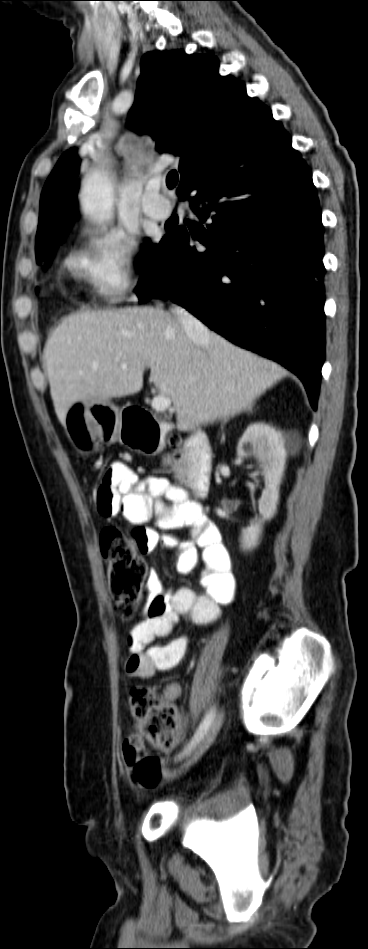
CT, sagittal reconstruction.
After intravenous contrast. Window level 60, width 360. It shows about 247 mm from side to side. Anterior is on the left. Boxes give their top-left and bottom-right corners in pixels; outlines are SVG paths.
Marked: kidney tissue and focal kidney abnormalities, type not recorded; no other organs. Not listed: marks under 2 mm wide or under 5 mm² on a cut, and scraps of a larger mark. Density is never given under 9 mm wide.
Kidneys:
Right kidney tissue: outline M258 422L271 424L278 430L281 429L283 431L287 459L283 470L275 513L273 517L263 525L260 539L257 545L254 547H245L242 544L241 531L246 529L252 521H258L261 519L259 501L263 495L265 484L262 468L257 461L250 455L252 451L251 444L248 442L243 446L247 456H240L237 454L238 445L244 432L250 427V424H255Z.
The right kidney has a focal lesion of 0.9 x 0.6 cm, anterior upper pole, at x1=242 y1=441 x2=254 y2=456. 1.9 x 1.3 cm focal lesion of the right kidney, posterior upper pole, at x1=282 y1=429 x2=304 y2=458; about 10 HU inside, near water density.